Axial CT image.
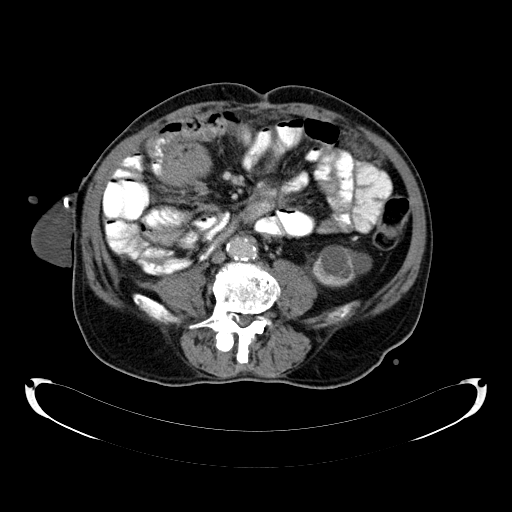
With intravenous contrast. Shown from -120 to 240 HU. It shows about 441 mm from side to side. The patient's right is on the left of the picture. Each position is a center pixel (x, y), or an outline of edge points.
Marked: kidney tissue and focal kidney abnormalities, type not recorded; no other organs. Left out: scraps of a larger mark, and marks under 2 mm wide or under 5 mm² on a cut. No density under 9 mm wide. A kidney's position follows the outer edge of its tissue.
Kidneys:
The right kidney is not seen on this cut. Left kidney tissue: outline (319, 253) (321, 253) (321, 264) (324, 272) (327, 275) (331, 275) (342, 279) (345, 279) (351, 272) (351, 269) (349, 266) (349, 263) (351, 263) (353, 265) (353, 268) (356, 274) (355, 279) (347, 284) (346, 286) (341, 288) (320, 284) (315, 277) (314, 267) (313, 266); the slice crosses its lower pole.
The left kidney has a focal lesion of 46 by 28 mm, anterolateral part, outline (331, 244) (338, 244) (340, 246) (343, 246) (347, 251) (353, 250) (357, 253) (369, 254) (373, 260) (372, 268) (368, 273) (356, 276) (350, 256) (349, 265) (351, 268) (351, 273) (346, 279) (326, 275) (321, 265) (321, 251) (324, 247) (327, 247); average density 15 HU, close to water in density.